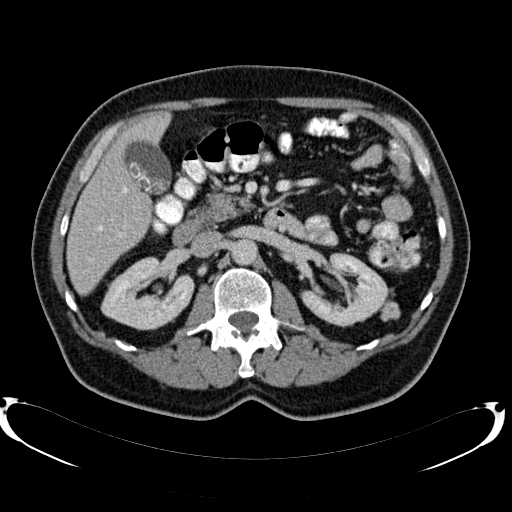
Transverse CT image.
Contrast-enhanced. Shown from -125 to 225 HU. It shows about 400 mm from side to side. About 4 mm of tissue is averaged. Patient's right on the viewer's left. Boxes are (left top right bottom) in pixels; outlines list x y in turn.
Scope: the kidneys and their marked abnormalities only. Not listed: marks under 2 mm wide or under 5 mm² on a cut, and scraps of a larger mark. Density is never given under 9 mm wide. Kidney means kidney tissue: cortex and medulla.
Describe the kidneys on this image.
Right kidney tissue: (100 256 196 331); the slice crosses its mid portion. The left renal parenchyma is at (300 251 390 328), cut through its mid portion.
Abnormality of the left kidney, lateral part, 16 x 14 mm, at (381 300 401 321); mean about 85 HU, darker than the nearby kidney tissue (about 115 HU).
The right kidney shows no marked abnormality here.